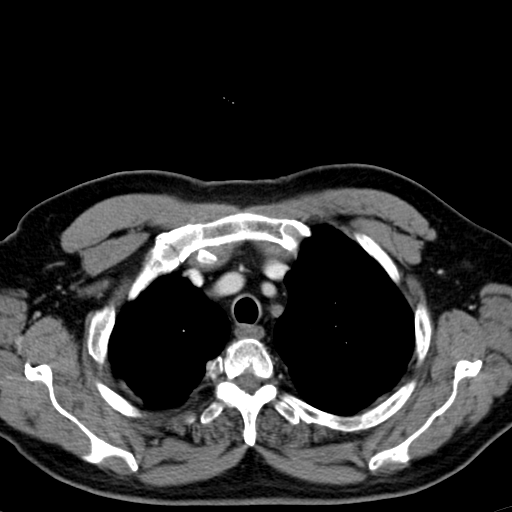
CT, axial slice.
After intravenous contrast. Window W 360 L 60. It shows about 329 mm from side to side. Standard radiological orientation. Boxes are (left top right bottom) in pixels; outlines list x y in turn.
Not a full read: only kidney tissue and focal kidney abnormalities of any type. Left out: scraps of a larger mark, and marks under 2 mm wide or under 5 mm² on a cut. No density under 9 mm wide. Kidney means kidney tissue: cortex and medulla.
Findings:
No kidney is on this slice, which lies roughly 19 cm above the level of the kidneys.